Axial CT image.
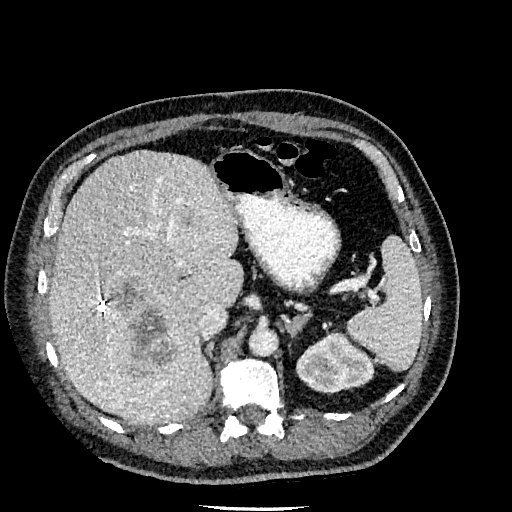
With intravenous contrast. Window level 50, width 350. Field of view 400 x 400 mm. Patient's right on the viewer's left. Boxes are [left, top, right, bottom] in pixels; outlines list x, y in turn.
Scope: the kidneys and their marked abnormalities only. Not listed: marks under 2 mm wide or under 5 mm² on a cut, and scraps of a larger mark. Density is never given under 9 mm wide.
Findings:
No right kidney on this image. Left kidney tissue: outline [330, 336, 341, 337, 351, 347, 362, 354, 368, 360, 372, 368, 372, 375, 366, 382, 359, 386, 336, 391, 335, 391, 337, 393, 326, 393, 318, 391, 311, 387, 300, 377, 297, 369, 299, 360, 308, 350], at the level of its upper pole.
No focal abnormality is recorded in the left kidney on this cut.